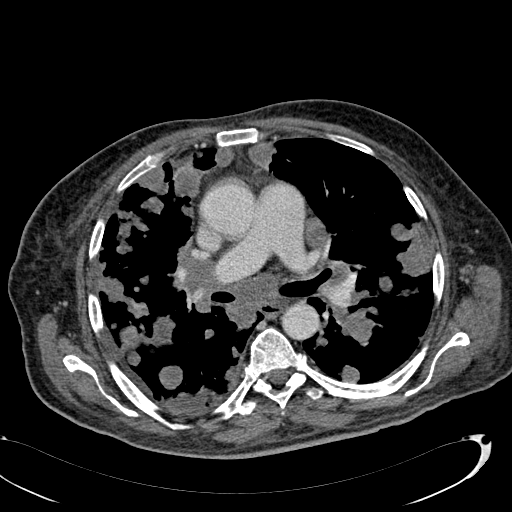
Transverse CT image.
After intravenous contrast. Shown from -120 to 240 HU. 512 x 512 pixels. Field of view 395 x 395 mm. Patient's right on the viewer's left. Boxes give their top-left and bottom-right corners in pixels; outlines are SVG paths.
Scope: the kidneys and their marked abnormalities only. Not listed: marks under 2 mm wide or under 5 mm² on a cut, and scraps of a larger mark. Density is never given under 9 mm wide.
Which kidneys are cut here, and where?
The slice lies above the level of the kidneys, by about 14 cm; no kidney tissue is cut.
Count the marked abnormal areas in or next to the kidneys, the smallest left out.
None.